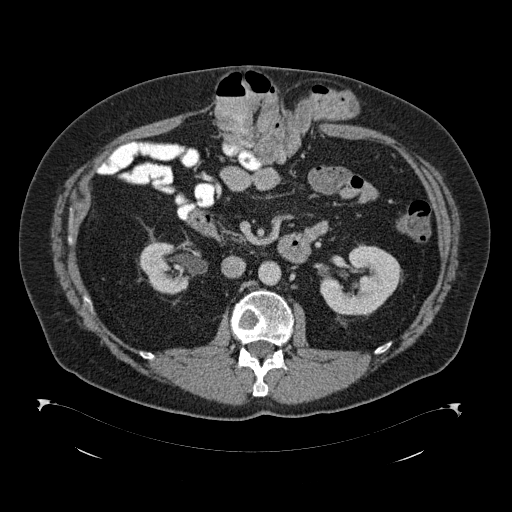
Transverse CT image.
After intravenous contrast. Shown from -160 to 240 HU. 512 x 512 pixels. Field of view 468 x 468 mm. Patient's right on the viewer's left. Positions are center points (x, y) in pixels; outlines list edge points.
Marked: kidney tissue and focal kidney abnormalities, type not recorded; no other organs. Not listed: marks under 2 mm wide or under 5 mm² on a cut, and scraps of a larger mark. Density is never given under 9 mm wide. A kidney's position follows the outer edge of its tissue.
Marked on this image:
Right kidney tissue: outline (153, 243) (169, 243) (173, 245) (173, 252) (171, 254) (167, 254) (163, 258) (163, 259) (167, 262) (170, 268) (166, 272) (166, 273) (172, 277) (187, 278) (188, 288) (186, 290) (175, 294) (166, 294) (156, 290) (150, 284) (141, 267) (140, 257) (145, 247), at the level of its interpolar region. Left kidney tissue: outline (360, 246) (372, 246) (383, 250) (394, 257) (400, 266) (400, 280) (391, 297) (376, 311) (368, 315) (344, 315) (336, 312) (331, 308) (321, 294) (320, 284) (325, 277) (332, 277) (341, 284) (342, 288) (346, 292) (350, 294) (354, 294) (358, 290) (359, 280) (370, 272) (370, 270) (368, 268) (354, 267) (350, 263) (349, 254), at the level of its interpolar region.
No focal abnormality is marked in either kidney on this image.